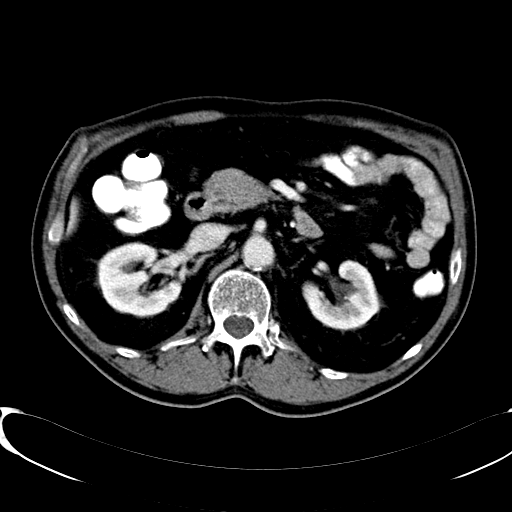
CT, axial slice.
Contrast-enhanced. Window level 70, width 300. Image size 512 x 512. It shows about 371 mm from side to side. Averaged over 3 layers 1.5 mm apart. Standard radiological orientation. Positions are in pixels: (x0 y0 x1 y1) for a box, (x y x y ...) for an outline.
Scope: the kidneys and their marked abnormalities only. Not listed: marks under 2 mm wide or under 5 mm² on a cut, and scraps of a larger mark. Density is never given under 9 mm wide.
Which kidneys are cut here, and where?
Right kidney tissue: outline (135 243 145 244 146 246 155 248 156 250 156 261 153 263 152 266 150 266 149 268 144 268 144 262 140 261 136 262 134 268 132 269 133 272 140 272 141 270 148 277 148 280 142 286 139 287 139 290 142 294 146 295 154 293 155 291 160 290 166 284 172 282 173 280 177 280 181 283 181 291 179 292 178 298 175 299 164 311 157 313 153 316 134 316 131 313 116 311 106 301 104 294 102 293 102 289 99 286 99 264 101 263 102 258 110 251 115 250 116 248 126 246 127 244); the slice crosses its interpolar region. Left kidney tissue: outline (344 261 355 261 358 264 364 266 368 270 368 272 371 275 371 278 373 279 375 290 377 291 378 301 380 302 380 309 366 324 364 324 362 327 353 328 352 330 339 330 337 328 328 327 319 320 317 320 313 316 311 310 309 309 308 303 306 302 304 295 305 283 311 282 319 288 320 292 322 294 318 295 320 297 325 298 332 305 341 304 345 300 346 295 350 293 352 289 351 284 339 275 339 266); the slice crosses its interpolar region.
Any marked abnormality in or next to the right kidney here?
No. No focal abnormality is marked in the right kidney on this image.
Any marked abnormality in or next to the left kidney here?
No. The left kidney shows no marked lesion here.